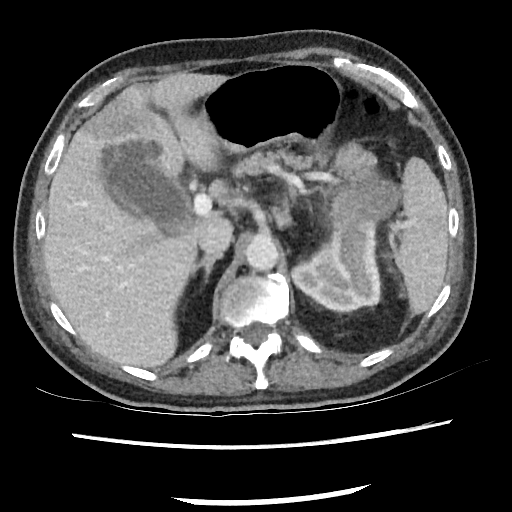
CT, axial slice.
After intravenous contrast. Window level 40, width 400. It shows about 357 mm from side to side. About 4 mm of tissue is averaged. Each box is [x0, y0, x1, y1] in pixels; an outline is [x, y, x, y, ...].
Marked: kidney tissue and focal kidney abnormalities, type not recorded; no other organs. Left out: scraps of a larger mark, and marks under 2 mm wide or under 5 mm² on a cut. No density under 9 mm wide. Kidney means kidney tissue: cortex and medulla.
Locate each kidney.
The right kidney is not seen on this cut. Left kidney tissue: outline [375, 220, 377, 222, 375, 257, 377, 260, 377, 265, 380, 273, 380, 301, 378, 304, 355, 310, 350, 313, 334, 312, 317, 303, 296, 286, 293, 278, 294, 269, 300, 263, 305, 262, 309, 259, 319, 249, 326, 238, 327, 232, 329, 233, 331, 231, 335, 231, 336, 229, 346, 229, 351, 226, 364, 225].
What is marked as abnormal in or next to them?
Abnormality of the left kidney, anterior part, 53 x 36 mm, outline [365, 170, 377, 171, 385, 180, 389, 181, 396, 186, 399, 192, 399, 201, 396, 208, 390, 214, 365, 225, 352, 226, 347, 229, 333, 229, 328, 218, 328, 212, 331, 203, 335, 197, 336, 191, 344, 186, 352, 176]; about 60 HU inside.